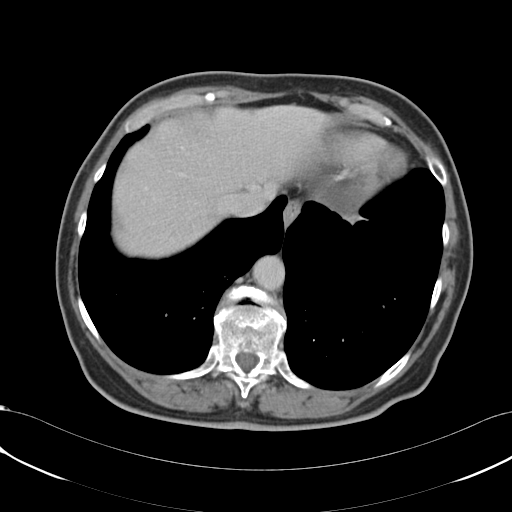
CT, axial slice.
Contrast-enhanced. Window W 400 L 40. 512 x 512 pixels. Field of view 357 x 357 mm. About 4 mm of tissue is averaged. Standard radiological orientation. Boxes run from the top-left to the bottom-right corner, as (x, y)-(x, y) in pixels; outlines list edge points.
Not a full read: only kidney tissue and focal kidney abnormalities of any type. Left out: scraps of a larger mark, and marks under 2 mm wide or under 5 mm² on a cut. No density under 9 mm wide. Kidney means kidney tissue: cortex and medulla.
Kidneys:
This slice is roughly 7 cm above the level of the kidneys and shows no kidney.